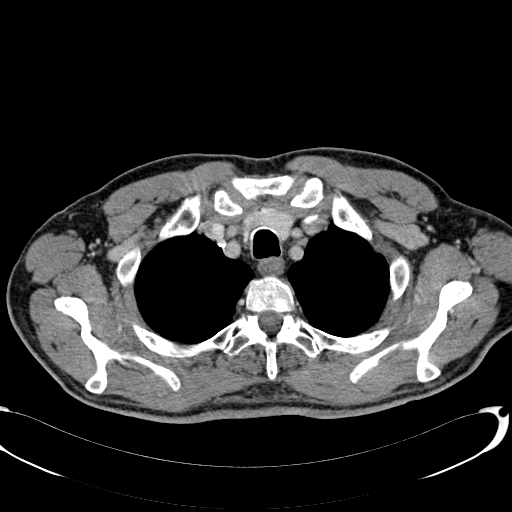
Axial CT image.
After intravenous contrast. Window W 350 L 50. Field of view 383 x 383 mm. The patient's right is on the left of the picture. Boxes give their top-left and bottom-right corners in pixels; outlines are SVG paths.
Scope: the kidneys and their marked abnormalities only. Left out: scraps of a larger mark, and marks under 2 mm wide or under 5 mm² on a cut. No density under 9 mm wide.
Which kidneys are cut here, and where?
This slice is about 27 cm above the level of the kidneys and shows no kidney.
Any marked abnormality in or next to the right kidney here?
No.
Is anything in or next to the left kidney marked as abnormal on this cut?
No.